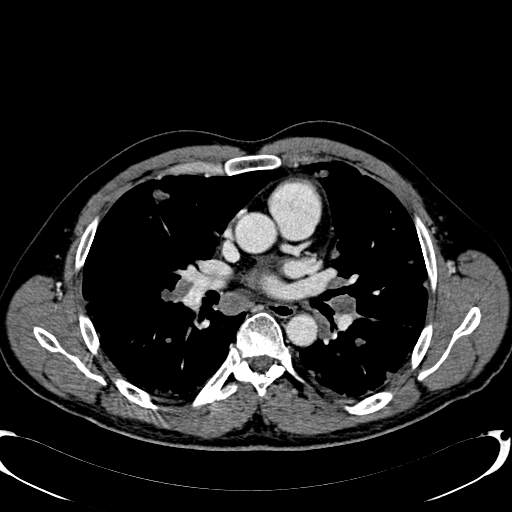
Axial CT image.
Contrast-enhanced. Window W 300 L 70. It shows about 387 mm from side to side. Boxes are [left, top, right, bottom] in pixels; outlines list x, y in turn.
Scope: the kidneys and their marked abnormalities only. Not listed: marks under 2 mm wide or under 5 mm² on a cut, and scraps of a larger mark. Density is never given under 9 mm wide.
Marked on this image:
No kidney is on this slice, which lies about 13 cm above the level of the kidney.